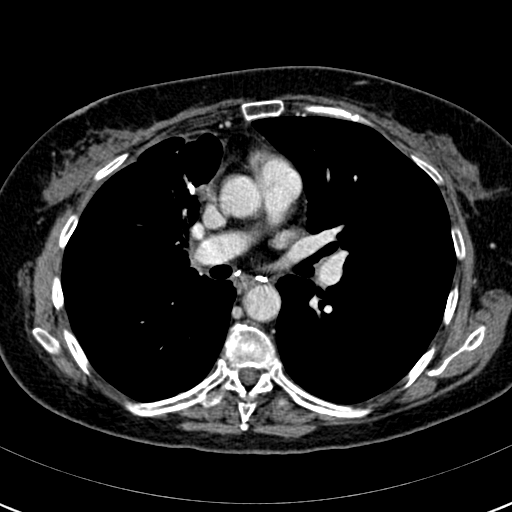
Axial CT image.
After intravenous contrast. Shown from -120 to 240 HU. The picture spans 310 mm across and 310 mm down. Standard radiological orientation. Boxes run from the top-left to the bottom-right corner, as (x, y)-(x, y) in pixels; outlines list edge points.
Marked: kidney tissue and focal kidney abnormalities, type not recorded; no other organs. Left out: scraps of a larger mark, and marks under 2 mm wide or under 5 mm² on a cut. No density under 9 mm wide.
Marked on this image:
The slice lies above the level of the kidneys, by about 12 cm; no kidney tissue is cut.